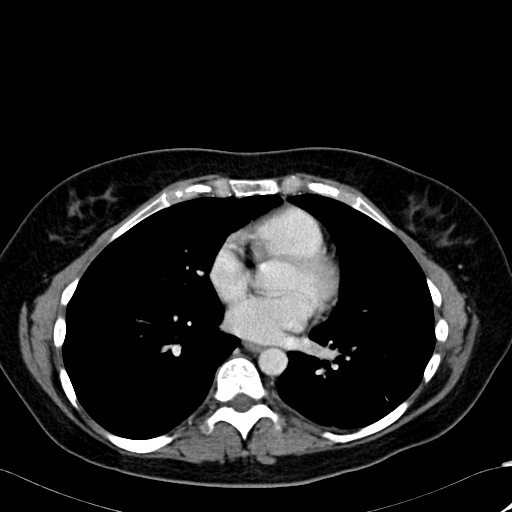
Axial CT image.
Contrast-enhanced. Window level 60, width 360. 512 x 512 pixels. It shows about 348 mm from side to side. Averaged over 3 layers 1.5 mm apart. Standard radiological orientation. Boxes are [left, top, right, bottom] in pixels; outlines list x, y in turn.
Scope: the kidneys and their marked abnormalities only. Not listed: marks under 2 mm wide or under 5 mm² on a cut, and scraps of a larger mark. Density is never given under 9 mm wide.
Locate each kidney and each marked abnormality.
The slice lies above the level of the kidneys, by about 10 cm; no kidney tissue is cut.